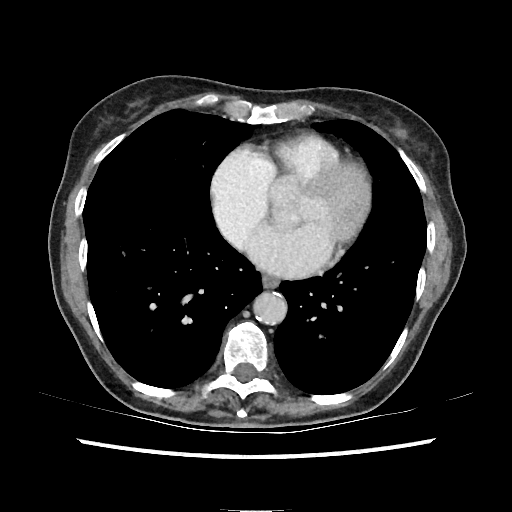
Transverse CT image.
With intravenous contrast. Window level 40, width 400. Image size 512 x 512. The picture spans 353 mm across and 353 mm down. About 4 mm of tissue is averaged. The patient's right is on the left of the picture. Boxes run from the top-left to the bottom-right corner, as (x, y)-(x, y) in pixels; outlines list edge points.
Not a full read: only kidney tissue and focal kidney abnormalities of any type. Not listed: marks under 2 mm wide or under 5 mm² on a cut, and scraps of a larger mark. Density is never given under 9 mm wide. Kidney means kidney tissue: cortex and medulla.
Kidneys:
The slice lies above the level of the kidneys, by about 9 cm; no kidney tissue is cut.